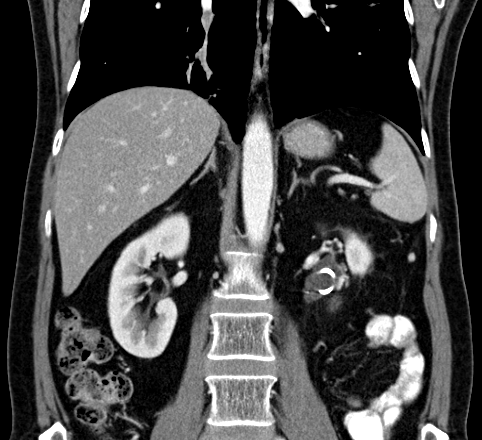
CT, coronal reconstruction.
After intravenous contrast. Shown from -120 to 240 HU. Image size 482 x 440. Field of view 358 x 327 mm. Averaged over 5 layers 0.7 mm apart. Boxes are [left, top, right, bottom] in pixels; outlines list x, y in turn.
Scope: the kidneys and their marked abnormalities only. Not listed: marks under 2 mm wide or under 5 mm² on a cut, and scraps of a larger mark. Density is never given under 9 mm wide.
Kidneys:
Right kidney tissue: outline [174, 215, 185, 216, 189, 225, 189, 241, 186, 251, 181, 257, 177, 257, 174, 259, 168, 259, 163, 255, 158, 253, 150, 263, 150, 265, 146, 269, 143, 269, 139, 272, 139, 275, 142, 278, 142, 281, 137, 286, 136, 289, 135, 310, 140, 322, 146, 329, 155, 320, 157, 316, 156, 306, 159, 302, 168, 298, 173, 301, 176, 305, 178, 311, 178, 319, 175, 324, 169, 343, 163, 353, 155, 358, 140, 358, 126, 351, 120, 345, 113, 334, 108, 311, 109, 290, 111, 286, 112, 272, 121, 253, 131, 242, 150, 231, 163, 220]. Left kidney tissue: outline [348, 231, 356, 233, 368, 245, 369, 249, 372, 252, 373, 259, 371, 266, 363, 276, 355, 276, 348, 269, 345, 259, 345, 237, 344, 235].
No focal abnormality is marked in either kidney on this image.